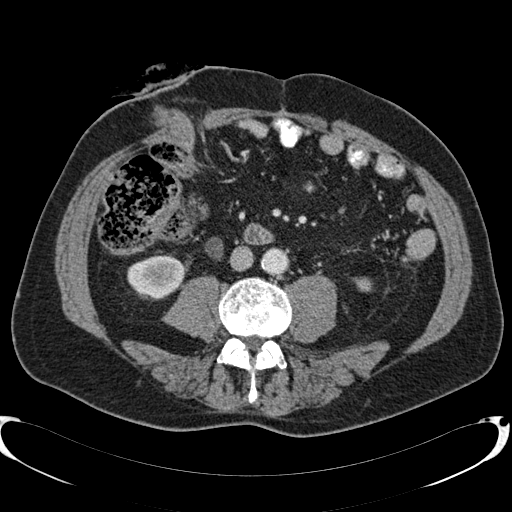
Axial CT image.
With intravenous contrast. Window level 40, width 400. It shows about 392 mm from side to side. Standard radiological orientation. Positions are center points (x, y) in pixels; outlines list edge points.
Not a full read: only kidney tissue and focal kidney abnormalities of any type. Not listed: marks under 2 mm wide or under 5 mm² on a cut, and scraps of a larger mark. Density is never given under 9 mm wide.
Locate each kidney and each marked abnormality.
Right kidney tissue: outline (157, 256) (174, 257) (176, 260) (180, 261) (184, 266) (184, 277) (178, 289) (164, 296) (163, 298) (155, 299) (151, 296) (138, 294) (135, 288) (129, 282) (128, 273) (129, 269) (133, 265) (140, 263) (141, 261) (147, 260) (150, 257); the slice crosses its lower pole. Left kidney center (363, 284).
No focal abnormality is marked in either kidney on this image.